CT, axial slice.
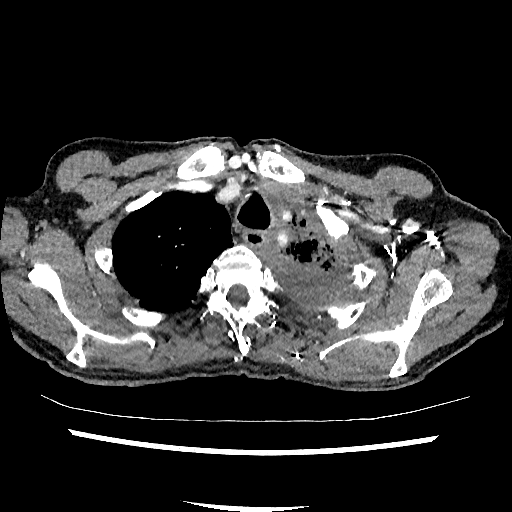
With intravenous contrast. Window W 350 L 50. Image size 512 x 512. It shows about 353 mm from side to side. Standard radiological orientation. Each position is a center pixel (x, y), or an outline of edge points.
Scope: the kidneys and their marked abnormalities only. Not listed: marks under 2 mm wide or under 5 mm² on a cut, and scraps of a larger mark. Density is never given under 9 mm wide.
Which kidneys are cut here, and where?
The slice lies above the level of the kidneys, by roughly 21 cm; no kidney tissue is cut.
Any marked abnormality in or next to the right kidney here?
No.
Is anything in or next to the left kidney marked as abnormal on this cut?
No.